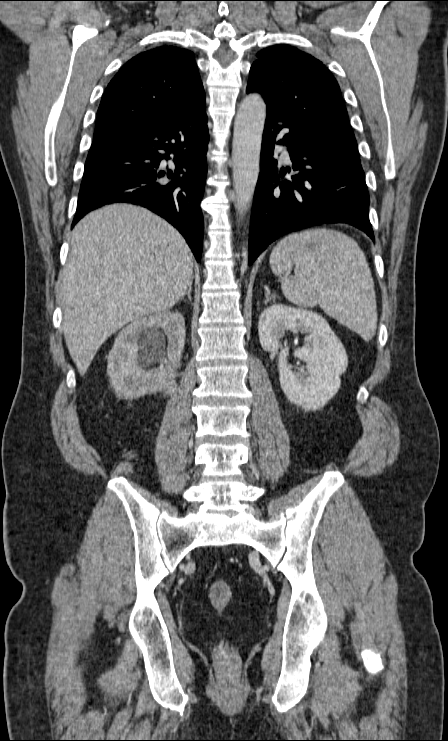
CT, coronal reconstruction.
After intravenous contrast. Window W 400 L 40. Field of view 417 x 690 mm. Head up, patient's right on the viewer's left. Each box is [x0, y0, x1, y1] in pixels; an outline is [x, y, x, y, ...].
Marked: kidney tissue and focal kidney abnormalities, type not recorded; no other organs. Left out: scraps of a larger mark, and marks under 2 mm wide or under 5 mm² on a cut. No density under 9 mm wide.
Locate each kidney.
Right kidney tissue: outline [164, 312, 176, 312, 180, 314, 184, 320, 185, 341, 183, 351, 180, 357, 180, 369, 177, 376, 177, 380, 175, 381, 171, 377, 166, 380, 164, 384, 164, 387, 166, 391, 155, 391, 153, 393, 147, 393, 143, 396, 134, 399, 124, 398, 112, 388, 111, 379, 108, 375, 107, 370, 108, 356, 114, 347, 116, 338, 119, 333, 131, 322, 142, 317, 155, 316, 157, 314, 162, 314]. Left kidney tissue: outline [275, 304, 281, 304, 287, 308, 308, 309, 322, 317, 328, 326, 335, 333, 346, 353, 348, 365, 347, 368, 342, 372, 339, 390, 335, 394, 333, 399, 324, 404, 317, 411, 311, 411, 291, 401, 284, 393, 279, 377, 281, 369, 285, 364, 290, 365, 294, 370, 296, 370, 299, 375, 304, 374, 301, 369, 304, 369, 306, 367, 306, 365, 300, 361, 297, 356, 294, 356, 294, 350, 301, 345, 303, 338, 305, 337, 304, 336, 297, 332, 289, 332, 282, 339, 284, 345, 278, 354, 270, 354, 263, 349, 262, 342, 259, 338, 260, 319, 263, 315, 263, 312].
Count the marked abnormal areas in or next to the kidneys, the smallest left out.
One.
Focal abnormality of the right kidney, at [163, 376, 177, 392]; seen only at its margin on this cut.
The left kidney shows no marked focal abnormality here.